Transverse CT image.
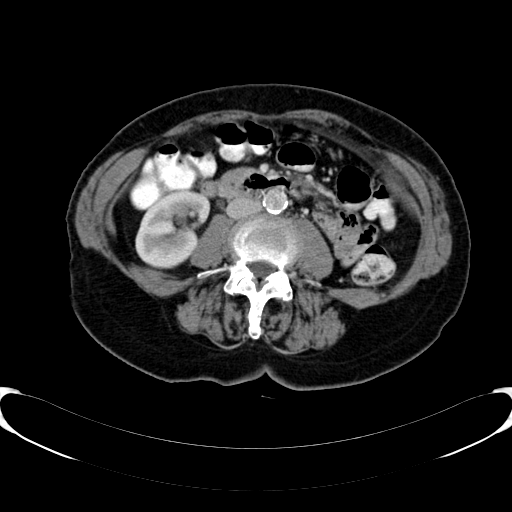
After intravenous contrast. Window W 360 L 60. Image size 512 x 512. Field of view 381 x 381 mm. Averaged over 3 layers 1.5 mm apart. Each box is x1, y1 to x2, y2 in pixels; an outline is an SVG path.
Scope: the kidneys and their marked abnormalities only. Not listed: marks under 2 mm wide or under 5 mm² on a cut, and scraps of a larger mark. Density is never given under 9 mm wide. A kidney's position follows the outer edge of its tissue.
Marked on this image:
The right renal parenchyma is at x1=133 y1=188 x2=212 y2=270. The left kidney is not seen on this cut.
No focal abnormality is marked in the right kidney on this image.